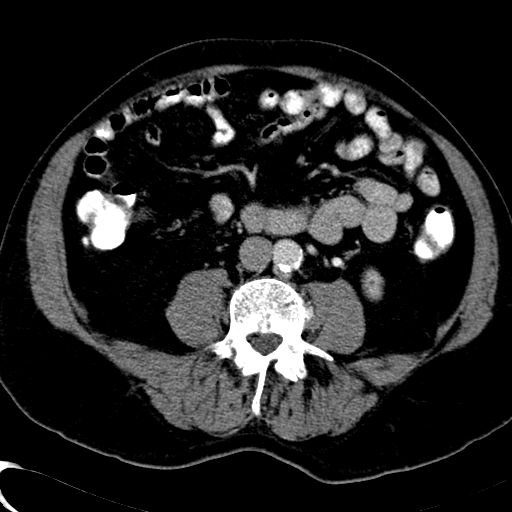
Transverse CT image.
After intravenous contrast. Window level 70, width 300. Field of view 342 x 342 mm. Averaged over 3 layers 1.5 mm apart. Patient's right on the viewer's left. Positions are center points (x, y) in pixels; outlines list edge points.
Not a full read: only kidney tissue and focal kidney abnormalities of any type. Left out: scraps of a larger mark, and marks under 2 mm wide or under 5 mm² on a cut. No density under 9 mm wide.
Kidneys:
The right kidney ends at about this level. Left kidney tissue: outline (367, 268) (377, 269) (379, 271) (379, 273) (382, 275) (383, 278) (382, 298) (378, 299) (377, 301) (373, 301) (372, 299) (368, 298) (367, 294) (365, 293) (364, 287) (362, 286) (362, 275) (364, 274) (364, 271), cut through its lower pole.
| Finding and side | Description | Size on this cut | Attenuation | Position |
|---|---|---|---|---|
| focal lesion, left kidney | smaller than 5 mm in this plane | - | - | center (373, 282) |